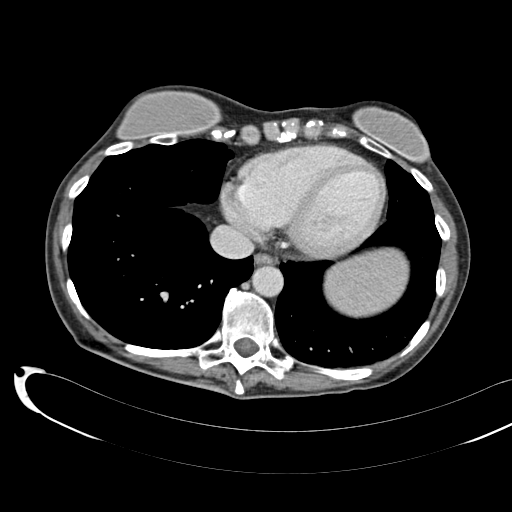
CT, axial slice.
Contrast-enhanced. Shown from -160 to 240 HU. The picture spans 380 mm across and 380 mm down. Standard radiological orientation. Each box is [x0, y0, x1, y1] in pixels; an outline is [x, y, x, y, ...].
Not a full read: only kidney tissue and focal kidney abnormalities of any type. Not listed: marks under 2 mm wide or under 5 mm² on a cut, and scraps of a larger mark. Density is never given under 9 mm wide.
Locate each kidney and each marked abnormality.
No kidney is on this slice, which lies about 3 cm above the level of the kidneys.